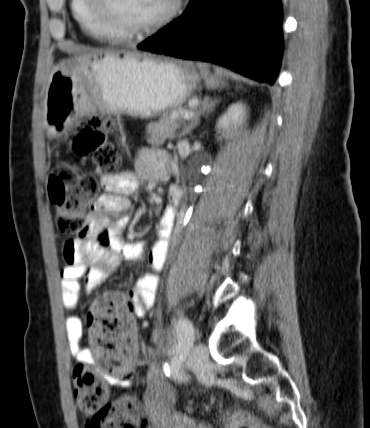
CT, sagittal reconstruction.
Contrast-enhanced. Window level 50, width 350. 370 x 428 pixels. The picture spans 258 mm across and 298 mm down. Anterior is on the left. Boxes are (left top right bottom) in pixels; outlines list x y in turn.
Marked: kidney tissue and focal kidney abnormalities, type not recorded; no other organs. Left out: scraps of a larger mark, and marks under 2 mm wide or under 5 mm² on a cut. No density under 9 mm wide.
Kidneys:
Left kidney tissue: (216 101 250 136).
No focal lesion is recorded in the left kidney on this cut.